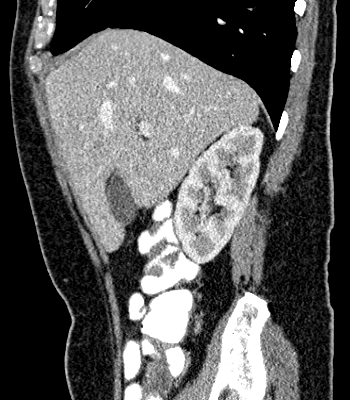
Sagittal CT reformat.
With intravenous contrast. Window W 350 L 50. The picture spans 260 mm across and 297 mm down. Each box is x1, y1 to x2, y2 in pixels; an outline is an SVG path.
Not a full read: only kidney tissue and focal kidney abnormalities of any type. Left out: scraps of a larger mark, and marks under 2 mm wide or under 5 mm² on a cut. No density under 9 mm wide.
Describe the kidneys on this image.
Right kidney tissue: x1=173 y1=124 x2=265 y2=264.
No focal abnormality is marked in the right kidney on this image.